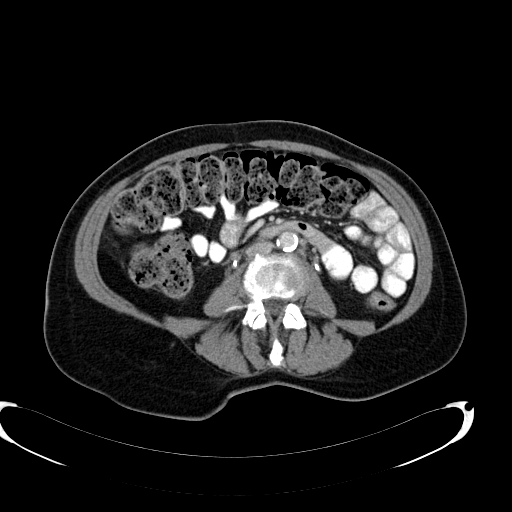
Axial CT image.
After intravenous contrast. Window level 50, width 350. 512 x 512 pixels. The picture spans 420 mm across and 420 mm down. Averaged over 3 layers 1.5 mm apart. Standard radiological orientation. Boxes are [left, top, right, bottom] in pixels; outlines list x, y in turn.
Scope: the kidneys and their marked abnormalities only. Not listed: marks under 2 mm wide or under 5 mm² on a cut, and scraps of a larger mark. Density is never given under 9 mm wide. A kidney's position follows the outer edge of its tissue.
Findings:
The slice lies below the level of the kidneys, by less than 3 cm; no kidney tissue is cut.